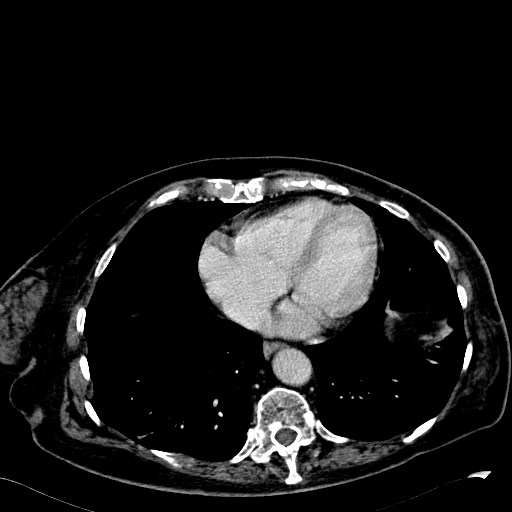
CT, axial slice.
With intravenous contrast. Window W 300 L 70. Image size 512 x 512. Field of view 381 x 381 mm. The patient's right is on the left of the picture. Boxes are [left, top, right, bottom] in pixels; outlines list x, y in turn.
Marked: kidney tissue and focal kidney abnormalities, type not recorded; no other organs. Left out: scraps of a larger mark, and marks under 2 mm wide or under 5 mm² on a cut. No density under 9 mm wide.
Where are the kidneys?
The slice lies above the level of the kidneys, by roughly 4 cm; no kidney tissue is cut.
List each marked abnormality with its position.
None.